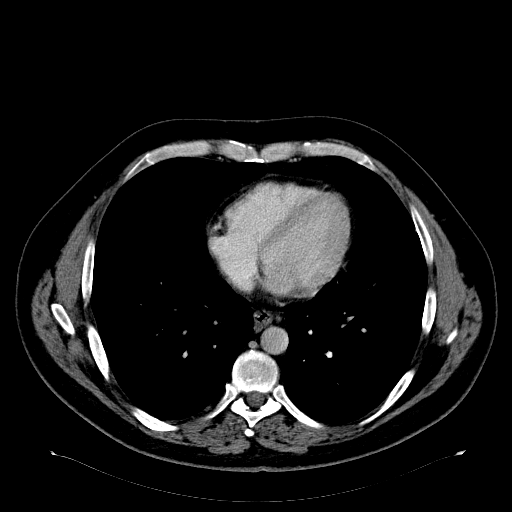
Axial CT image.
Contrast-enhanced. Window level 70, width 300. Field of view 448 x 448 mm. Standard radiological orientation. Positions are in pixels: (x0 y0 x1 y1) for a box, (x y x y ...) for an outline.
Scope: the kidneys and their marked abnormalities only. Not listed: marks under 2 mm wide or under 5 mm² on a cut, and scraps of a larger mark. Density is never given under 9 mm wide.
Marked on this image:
No kidney is on this slice, which lies about 10 cm above the level of the kidneys.